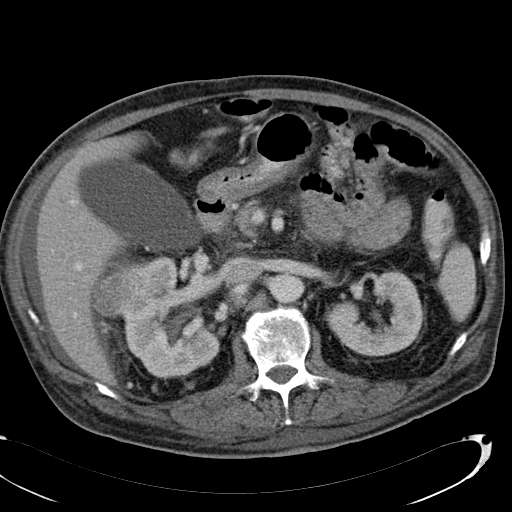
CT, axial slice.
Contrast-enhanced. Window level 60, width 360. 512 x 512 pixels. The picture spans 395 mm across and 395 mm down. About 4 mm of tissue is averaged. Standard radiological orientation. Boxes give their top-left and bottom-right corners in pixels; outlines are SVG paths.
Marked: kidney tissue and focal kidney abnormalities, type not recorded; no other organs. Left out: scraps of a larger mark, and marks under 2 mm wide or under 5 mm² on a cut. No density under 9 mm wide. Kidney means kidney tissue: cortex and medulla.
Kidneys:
Right kidney tissue: outline M161 257H169L174 262L176 267L175 286L169 293V308L165 316L161 320L162 325L165 329L168 344L175 348H177L181 345H186L192 339L199 337L202 332H209L213 334L219 343L218 352L209 363L197 368L184 376H175L167 378H160L151 374L146 369L143 363L132 353L130 348L128 347L126 337V322L124 319L126 314H128L135 308L138 300L139 289L141 287V280L138 269L145 265L142 263H148Z. The left renal parenchyma is at x1=326 y1=270 x2=425 y2=358.
| Finding | Site and notes | Size | Density | Location |
|---|---|---|---|---|
| focal abnormality, right kidney | anterolateral part | 46 by 35 mm | attenuation near 70 HU, hypodense to the adjacent parenchyma (105 HU) | outline M132 266H135L138 269L141 279V288L139 290L138 301L135 309L129 314L118 315L113 317L99 314L93 303V291L95 286L102 279L123 267Z |
The left kidney shows no marked focal abnormality here.